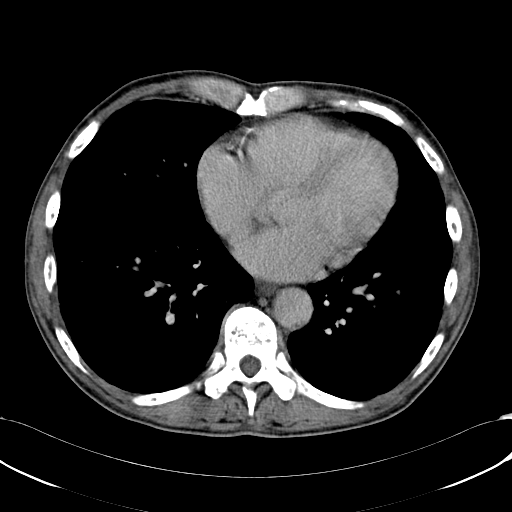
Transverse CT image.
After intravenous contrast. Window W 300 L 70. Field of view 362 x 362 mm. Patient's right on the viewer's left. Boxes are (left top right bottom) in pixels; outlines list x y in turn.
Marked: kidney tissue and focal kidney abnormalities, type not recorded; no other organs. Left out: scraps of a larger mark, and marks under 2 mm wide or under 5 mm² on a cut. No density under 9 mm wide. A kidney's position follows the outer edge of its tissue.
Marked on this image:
No kidney is on this slice, which lies roughly 8 cm above the level of the kidneys.